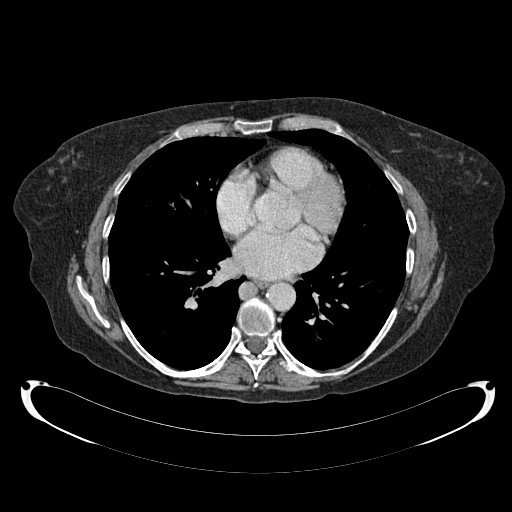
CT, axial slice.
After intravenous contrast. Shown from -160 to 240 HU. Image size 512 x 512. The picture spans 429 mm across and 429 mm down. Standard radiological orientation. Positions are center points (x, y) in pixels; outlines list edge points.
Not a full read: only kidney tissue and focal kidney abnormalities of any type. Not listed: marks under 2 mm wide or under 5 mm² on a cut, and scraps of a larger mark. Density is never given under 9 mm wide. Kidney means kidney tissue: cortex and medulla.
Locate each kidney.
The slice lies above the level of the kidney, by about 10 cm; no kidney tissue is cut.
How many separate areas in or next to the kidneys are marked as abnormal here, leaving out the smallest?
None.